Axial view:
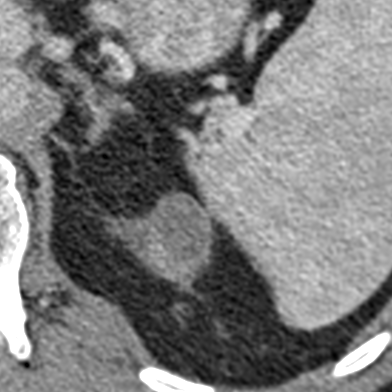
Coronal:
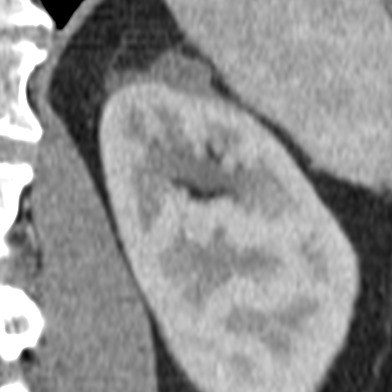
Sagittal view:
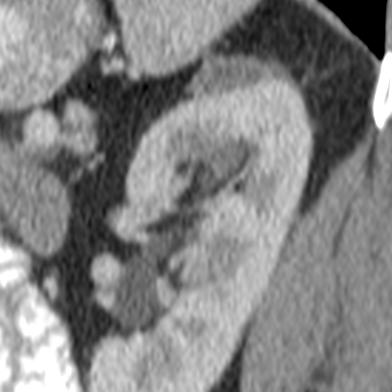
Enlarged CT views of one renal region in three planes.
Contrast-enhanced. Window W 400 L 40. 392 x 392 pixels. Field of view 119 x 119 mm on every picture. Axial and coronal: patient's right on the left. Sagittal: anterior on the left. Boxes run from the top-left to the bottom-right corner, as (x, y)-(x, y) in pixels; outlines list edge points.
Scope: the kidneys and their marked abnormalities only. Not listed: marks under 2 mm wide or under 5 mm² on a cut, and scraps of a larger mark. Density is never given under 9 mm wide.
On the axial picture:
Left kidney tissue: outline (153, 210) (157, 211) (157, 232) (160, 238) (178, 256) (195, 257) (202, 253) (205, 254) (205, 259) (194, 279) (194, 284) (189, 291) (180, 290) (175, 285) (172, 285) (170, 280) (163, 279) (147, 268) (140, 261) (134, 247) (126, 239) (126, 226) (132, 220) (144, 214) (149, 214), cut through its upper third.
| Finding | Site and notes | Size | Density | Location |
|---|---|---|---|---|
| focal abnormality, left kidney | anterolateral part | 20 mm | about 30 HU inside | (155, 192)-(210, 259) |
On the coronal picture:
Left kidney tissue: outline (143, 70) (151, 70) (162, 83) (174, 89) (182, 89) (190, 94) (206, 94) (214, 88) (221, 95) (225, 103) (233, 105) (251, 115) (269, 133) (275, 136) (285, 152) (296, 163) (305, 180) (318, 193) (320, 201) (338, 222) (355, 252) (359, 261) (360, 271) (358, 299) (342, 350) (326, 374) (325, 380) (318, 391) (201, 391) (197, 385) (185, 374) (165, 343) (155, 315) (145, 299) (131, 262) (123, 249) (111, 194) (103, 174) (100, 154) (100, 119) (103, 106) (119, 84) (130, 75).
| Finding | Site and notes | Size | Density | Location |
|---|---|---|---|---|
| focal abnormality, left kidney | upper third | 18 mm | - | (150, 52)-(213, 96) |
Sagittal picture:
Left kidney tissue: outline (249, 55) (259, 56) (270, 66) (292, 78) (298, 91) (304, 97) (311, 124) (310, 162) (304, 191) (300, 197) (294, 222) (284, 250) (279, 255) (267, 292) (255, 308) (242, 340) (237, 345) (225, 371) (208, 391) (88, 391) (88, 369) (91, 356) (107, 334) (121, 334) (125, 337) (129, 337) (133, 334) (149, 333) (162, 321) (167, 311) (170, 295) (180, 285) (181, 269) (186, 250) (197, 228) (202, 224) (206, 215) (221, 196) (240, 185) (251, 160) (251, 157) (246, 154) (231, 163) (186, 166) (181, 190) (176, 196) (171, 210) (159, 218) (146, 218) (134, 212) (128, 203) (128, 175) (133, 156) (139, 149) (144, 135) (151, 126) (157, 123) (163, 115) (176, 105) (183, 103) (191, 91) (199, 97) (201, 97) (209, 94) (218, 94) (226, 89) (237, 89) (244, 84) (253, 84) (256, 81) (258, 72) (250, 63) (cut off by the picture's edge).
| Finding | Site and notes | Size | Density | Location |
|---|---|---|---|---|
| focal abnormality, left kidney | upper third | 20 mm | - | (193, 52)-(260, 99) |
The focal abnormality at (155, 192)-(210, 259) (axial), (150, 52)-(213, 96) (coronal) and (193, 52)-(260, 99) (sagittal) is one and the same: left kidney, upper third, 18 mm wide, 19 mm deep and 13 mm tall on these cuts.